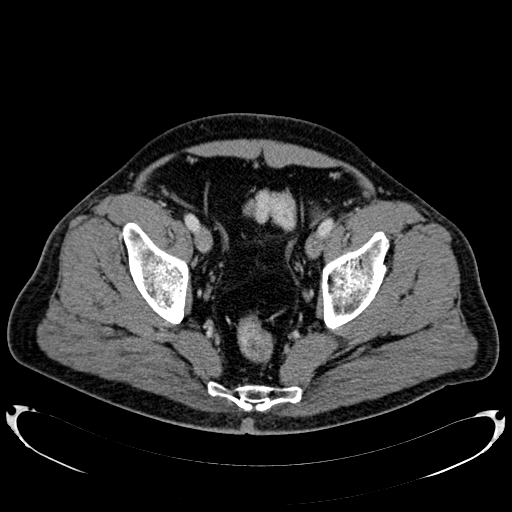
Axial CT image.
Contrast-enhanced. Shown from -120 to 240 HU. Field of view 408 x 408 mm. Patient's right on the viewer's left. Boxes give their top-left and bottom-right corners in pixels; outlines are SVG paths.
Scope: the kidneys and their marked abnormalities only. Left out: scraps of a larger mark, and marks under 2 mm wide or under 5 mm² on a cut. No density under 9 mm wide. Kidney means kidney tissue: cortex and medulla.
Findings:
The slice lies below the level of the kidneys, by roughly 11 cm; no kidney tissue is cut.